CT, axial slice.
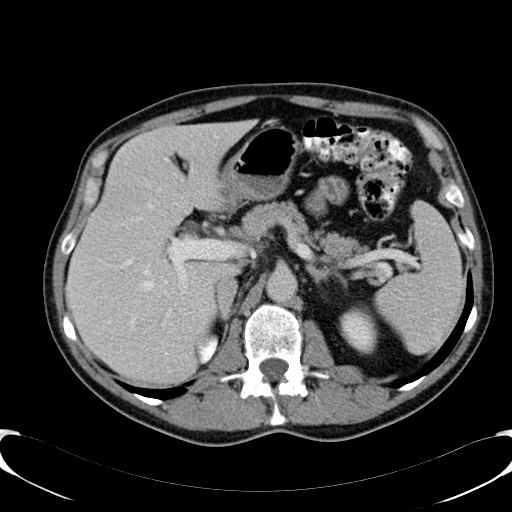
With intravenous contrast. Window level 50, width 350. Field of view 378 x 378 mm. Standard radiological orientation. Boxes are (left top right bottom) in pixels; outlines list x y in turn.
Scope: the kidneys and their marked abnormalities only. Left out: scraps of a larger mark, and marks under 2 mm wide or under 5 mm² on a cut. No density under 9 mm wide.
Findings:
The right kidney is not seen on this cut. Left kidney tissue: (344 315 375 350), at the level of its upper third.
No focal abnormality is marked in the left kidney on this image.